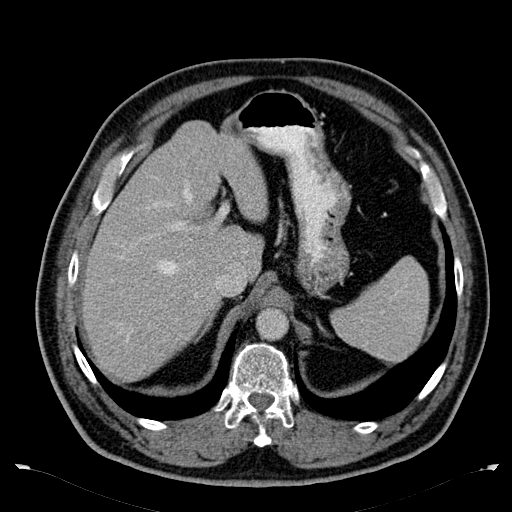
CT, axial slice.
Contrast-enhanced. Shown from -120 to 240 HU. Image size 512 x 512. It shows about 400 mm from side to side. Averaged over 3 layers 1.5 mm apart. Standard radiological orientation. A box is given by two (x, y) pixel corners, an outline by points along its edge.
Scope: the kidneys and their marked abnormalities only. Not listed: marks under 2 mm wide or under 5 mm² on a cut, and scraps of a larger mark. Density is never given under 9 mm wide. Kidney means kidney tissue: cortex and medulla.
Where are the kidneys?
No kidney is on this slice, which lies less than 3 cm above the level of the kidneys.
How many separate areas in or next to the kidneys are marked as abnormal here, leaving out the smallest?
None.